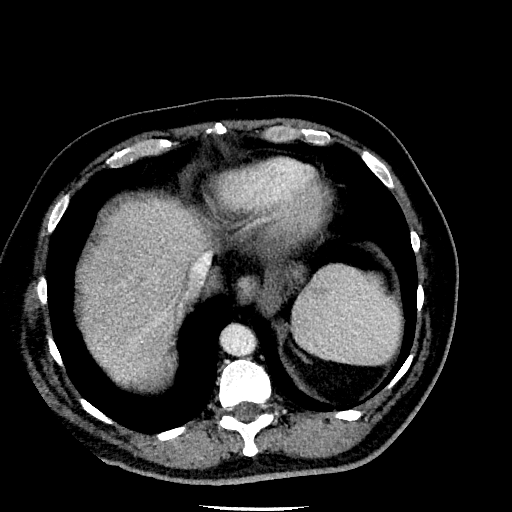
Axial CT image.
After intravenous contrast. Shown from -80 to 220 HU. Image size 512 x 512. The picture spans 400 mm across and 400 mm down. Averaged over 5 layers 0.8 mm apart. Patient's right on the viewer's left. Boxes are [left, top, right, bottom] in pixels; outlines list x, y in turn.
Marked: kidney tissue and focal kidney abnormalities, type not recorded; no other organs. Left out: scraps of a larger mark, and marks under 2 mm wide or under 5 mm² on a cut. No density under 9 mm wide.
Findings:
The slice lies above the level of the kidney, by less than 3 cm; no kidney tissue is cut.